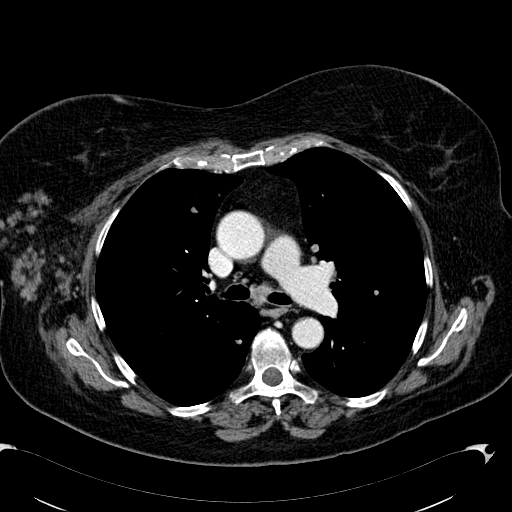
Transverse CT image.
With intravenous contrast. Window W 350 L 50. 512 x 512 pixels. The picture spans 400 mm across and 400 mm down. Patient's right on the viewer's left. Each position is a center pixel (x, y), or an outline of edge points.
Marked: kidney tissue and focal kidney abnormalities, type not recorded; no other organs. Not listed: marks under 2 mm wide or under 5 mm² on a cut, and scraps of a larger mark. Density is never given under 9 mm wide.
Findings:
The slice lies above the level of the kidneys, by about 14 cm; no kidney tissue is cut.